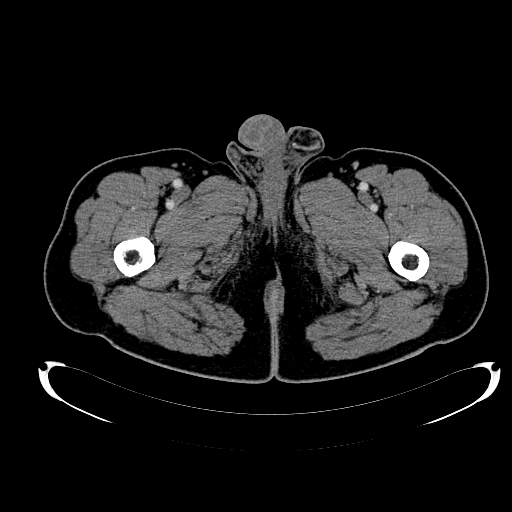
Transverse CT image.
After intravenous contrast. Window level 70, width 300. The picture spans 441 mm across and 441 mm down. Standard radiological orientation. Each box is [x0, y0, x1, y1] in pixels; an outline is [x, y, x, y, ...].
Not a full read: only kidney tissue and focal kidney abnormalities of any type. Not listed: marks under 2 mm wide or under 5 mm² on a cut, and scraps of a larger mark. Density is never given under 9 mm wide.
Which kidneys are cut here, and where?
No kidney is on this slice, which lies roughly 24 cm below the level of the kidneys.
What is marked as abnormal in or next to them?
None.